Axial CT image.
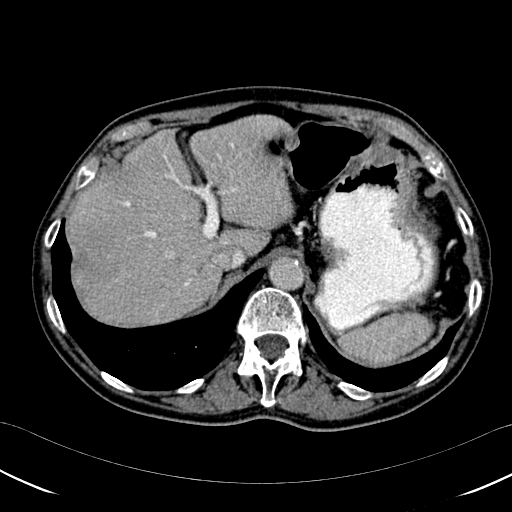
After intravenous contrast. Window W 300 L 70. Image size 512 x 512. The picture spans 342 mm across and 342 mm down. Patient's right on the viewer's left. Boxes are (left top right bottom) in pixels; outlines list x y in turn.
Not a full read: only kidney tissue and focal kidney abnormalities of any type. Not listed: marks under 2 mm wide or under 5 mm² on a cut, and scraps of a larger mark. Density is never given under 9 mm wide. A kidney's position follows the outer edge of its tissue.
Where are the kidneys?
This slice is about 3 cm above the level of the kidneys and shows no kidney.
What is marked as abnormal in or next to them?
None.